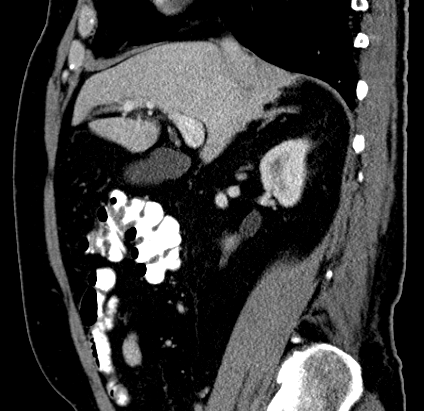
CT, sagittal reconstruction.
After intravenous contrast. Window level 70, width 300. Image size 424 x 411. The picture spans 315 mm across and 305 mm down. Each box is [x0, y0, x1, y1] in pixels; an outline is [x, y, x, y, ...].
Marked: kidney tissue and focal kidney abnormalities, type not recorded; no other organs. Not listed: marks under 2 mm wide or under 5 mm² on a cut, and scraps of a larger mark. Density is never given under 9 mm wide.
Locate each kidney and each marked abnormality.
Right kidney tissue: in two parts, [223, 234, 238, 250] and outline [296, 138, 309, 139, 311, 142, 311, 149, 306, 160, 306, 183, 300, 199, 295, 205, 286, 208, 281, 205, 276, 198, 264, 188, 261, 179, 260, 165, 262, 158, 273, 147, 288, 139].
The right kidney shows no marked focal abnormality here.